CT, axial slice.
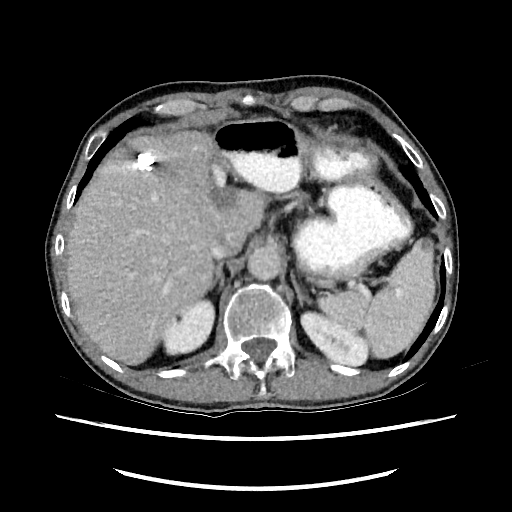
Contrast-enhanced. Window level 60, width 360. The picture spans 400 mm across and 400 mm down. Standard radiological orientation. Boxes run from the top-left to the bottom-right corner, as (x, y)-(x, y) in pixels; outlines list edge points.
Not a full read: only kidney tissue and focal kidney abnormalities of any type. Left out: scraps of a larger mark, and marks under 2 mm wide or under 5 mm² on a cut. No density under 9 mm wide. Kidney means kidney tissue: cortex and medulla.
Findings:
The right renal parenchyma is at (164, 300)-(216, 356), at the level of its upper pole. Left kidney (299, 313)-(368, 368), at the level of its upper pole.
No focal abnormality is marked in either kidney on this image.